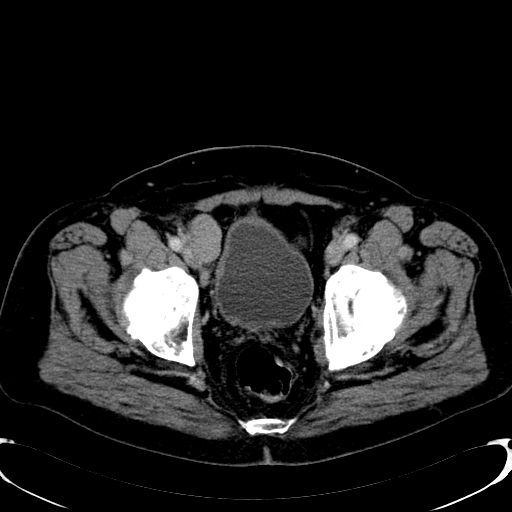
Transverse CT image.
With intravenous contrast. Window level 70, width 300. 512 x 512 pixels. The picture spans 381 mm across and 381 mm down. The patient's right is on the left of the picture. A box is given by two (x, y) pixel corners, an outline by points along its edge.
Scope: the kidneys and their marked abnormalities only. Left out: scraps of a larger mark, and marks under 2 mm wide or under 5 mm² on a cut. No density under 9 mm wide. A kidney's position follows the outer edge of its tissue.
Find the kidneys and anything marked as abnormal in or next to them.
The slice lies below the level of the kidneys, by about 16 cm; no kidney tissue is cut.